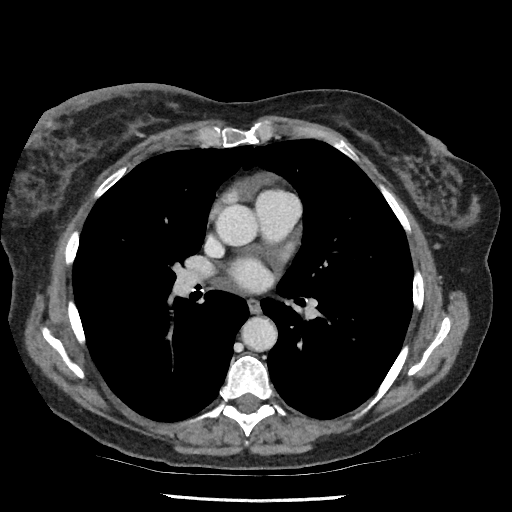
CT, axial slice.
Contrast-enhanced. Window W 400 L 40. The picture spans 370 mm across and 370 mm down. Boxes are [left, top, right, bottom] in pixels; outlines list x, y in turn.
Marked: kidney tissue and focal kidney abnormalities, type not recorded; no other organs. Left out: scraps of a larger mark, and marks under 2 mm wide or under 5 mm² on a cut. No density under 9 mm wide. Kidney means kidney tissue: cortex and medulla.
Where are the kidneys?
This slice is about 14 cm above the level of the kidneys and shows no kidney.
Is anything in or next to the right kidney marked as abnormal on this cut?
No.
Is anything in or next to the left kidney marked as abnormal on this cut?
No.